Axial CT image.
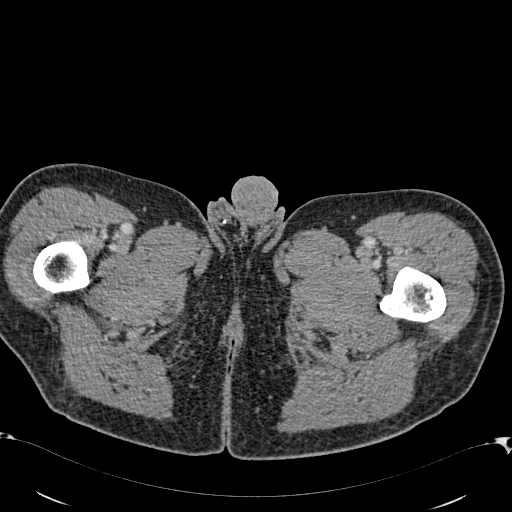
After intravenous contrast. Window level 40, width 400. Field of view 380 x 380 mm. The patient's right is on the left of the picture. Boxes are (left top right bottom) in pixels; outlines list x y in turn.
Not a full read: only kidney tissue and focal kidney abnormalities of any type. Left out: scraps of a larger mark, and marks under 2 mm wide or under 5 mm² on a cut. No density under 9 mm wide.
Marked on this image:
The slice lies below the level of the kidneys, by about 18 cm; no kidney tissue is cut.